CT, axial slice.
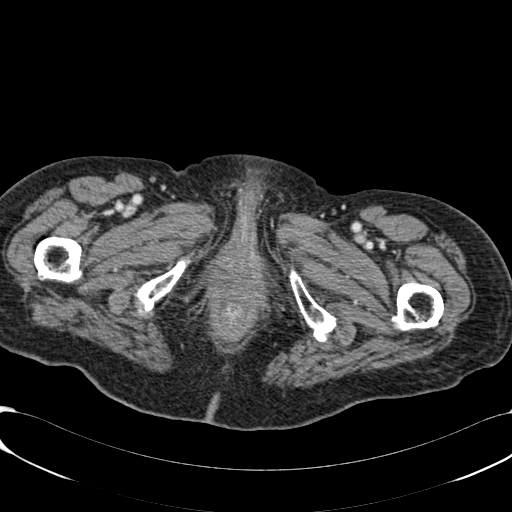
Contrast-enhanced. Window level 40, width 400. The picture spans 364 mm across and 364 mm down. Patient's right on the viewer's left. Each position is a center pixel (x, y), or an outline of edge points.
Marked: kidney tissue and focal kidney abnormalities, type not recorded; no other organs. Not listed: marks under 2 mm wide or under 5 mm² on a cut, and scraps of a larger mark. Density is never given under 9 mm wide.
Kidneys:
The slice lies below the level of the kidneys, by roughly 21 cm; no kidney tissue is cut.